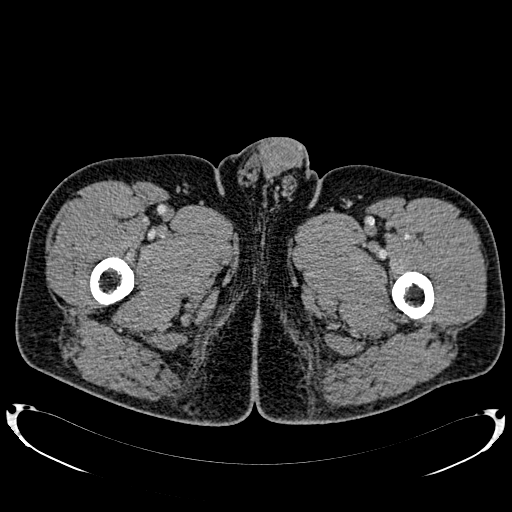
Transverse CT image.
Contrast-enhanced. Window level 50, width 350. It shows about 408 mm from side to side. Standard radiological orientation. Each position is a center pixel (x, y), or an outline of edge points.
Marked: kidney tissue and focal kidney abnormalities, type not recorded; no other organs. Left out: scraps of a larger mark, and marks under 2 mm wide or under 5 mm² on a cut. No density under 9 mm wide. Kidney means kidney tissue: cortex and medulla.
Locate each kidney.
No kidney is on this slice, which lies about 23 cm below the level of the kidneys.
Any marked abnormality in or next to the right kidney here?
No.
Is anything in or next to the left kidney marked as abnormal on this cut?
No.